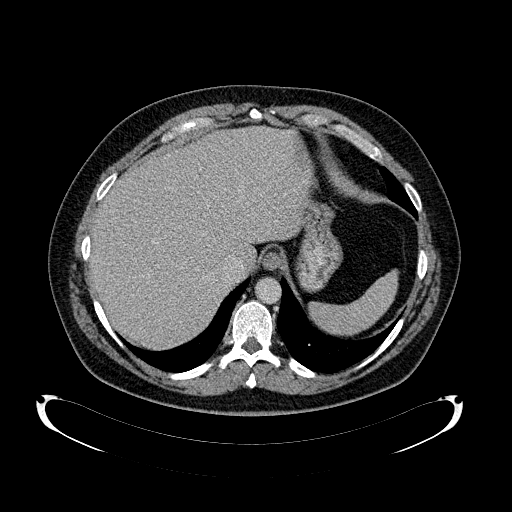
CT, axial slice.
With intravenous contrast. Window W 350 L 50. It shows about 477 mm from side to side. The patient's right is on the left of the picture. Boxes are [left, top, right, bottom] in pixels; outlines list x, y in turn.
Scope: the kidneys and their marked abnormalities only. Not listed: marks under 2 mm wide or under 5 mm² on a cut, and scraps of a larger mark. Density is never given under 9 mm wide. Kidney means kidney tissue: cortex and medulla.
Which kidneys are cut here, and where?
No kidney is on this slice, which lies about 5 cm above the level of the kidneys.
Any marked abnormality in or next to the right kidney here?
No.
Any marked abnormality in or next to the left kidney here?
No.